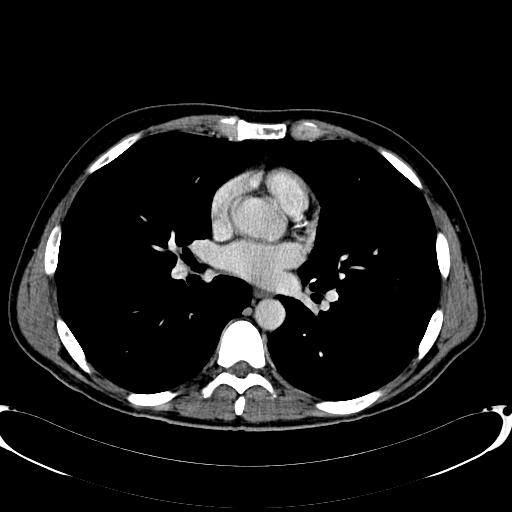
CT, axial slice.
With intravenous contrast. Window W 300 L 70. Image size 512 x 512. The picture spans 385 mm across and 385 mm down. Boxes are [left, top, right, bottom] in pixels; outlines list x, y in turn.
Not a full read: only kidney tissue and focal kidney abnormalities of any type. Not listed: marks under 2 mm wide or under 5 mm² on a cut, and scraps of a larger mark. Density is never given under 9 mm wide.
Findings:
The slice lies above the level of the kidneys, by roughly 14 cm; no kidney tissue is cut.